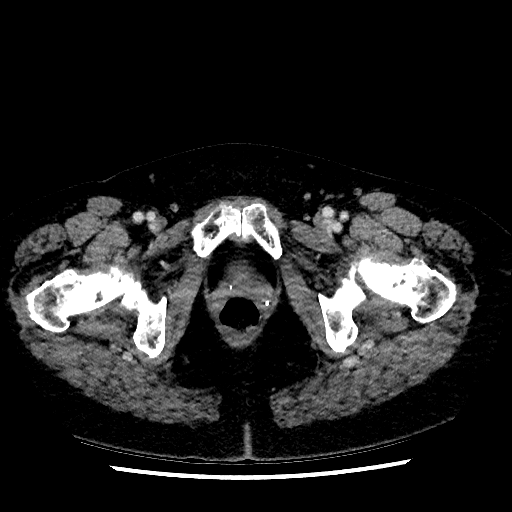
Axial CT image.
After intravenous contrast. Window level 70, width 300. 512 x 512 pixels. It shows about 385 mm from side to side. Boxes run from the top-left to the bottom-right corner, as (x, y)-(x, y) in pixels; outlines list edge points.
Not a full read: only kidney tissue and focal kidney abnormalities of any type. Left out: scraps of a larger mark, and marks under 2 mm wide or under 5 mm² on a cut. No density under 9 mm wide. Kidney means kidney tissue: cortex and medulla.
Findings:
The slice lies below the level of the kidneys, by roughly 21 cm; no kidney tissue is cut.